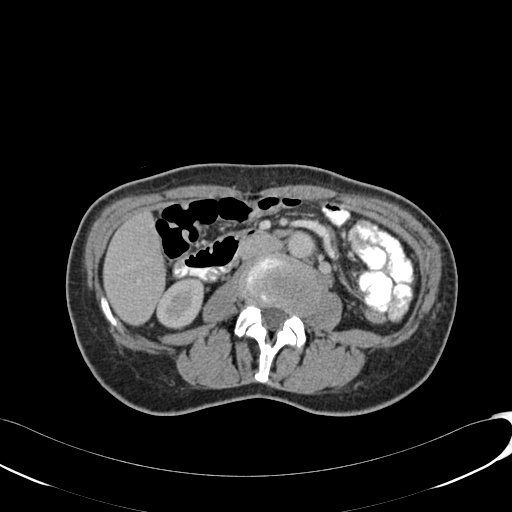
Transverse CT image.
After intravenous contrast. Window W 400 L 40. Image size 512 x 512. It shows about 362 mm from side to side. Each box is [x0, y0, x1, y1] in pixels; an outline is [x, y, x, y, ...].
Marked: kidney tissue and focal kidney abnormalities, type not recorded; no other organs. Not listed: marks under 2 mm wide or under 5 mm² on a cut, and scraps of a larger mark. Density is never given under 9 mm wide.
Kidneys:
The right renal parenchyma is at [155, 277, 206, 332]; the slice crosses its lower third. The left kidney is not seen on this cut.
No focal abnormality is marked in the right kidney on this image.